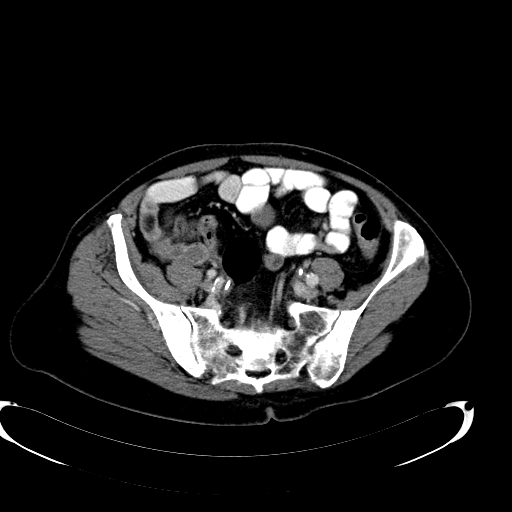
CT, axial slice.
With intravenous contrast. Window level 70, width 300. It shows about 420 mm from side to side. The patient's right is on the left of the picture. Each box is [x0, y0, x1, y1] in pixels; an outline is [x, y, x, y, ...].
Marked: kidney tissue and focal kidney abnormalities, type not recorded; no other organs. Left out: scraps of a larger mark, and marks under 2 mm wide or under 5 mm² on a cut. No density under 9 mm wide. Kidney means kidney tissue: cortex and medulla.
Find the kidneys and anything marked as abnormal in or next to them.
This slice is roughly 9 cm below the level of the kidneys and shows no kidney.